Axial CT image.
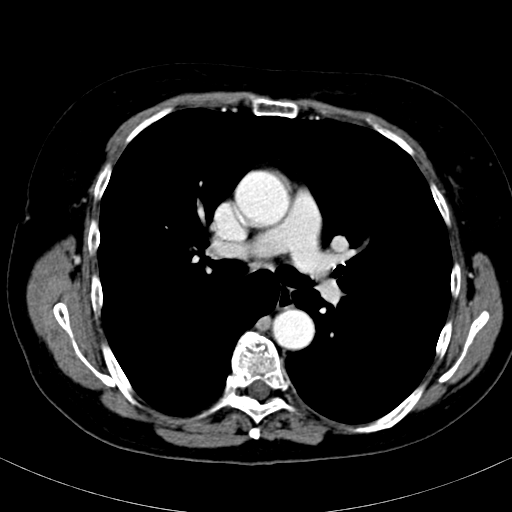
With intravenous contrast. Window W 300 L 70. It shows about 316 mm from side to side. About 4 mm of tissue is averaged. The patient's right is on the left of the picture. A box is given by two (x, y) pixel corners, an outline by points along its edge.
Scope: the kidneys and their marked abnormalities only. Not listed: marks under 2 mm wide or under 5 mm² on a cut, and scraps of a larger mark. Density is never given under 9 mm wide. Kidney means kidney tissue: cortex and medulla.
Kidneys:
The slice lies above the level of the kidneys, by roughly 9 cm; no kidney tissue is cut.